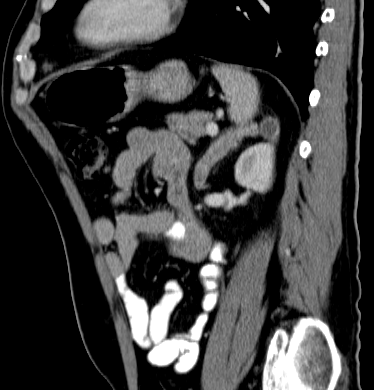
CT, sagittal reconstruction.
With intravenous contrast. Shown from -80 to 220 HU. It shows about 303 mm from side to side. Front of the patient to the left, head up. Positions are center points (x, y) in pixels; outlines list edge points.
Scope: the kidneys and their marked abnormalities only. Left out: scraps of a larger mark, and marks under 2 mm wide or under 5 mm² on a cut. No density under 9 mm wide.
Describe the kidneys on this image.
Left kidney tissue: outline (261, 142) (273, 142) (275, 144) (275, 177) (273, 179) (273, 185) (271, 189) (265, 194) (250, 192) (240, 187) (236, 183) (234, 178) (235, 165) (240, 155) (247, 148).